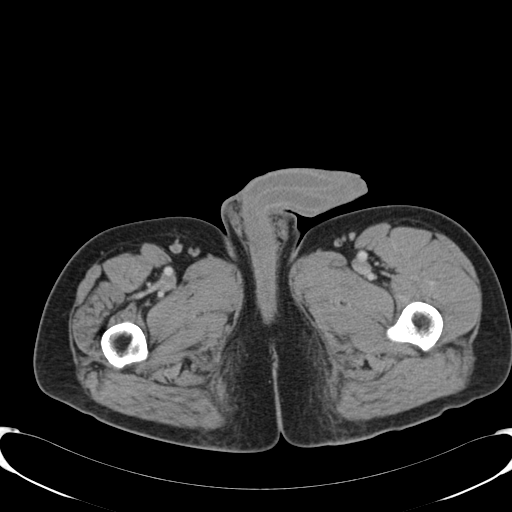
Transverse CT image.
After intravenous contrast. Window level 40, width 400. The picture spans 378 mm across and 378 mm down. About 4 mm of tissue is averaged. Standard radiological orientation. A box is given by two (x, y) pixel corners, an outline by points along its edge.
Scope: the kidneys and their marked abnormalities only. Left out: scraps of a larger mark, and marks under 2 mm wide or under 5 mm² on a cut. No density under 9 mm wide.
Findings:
This slice is about 22 cm below the level of the kidney and shows no kidney.